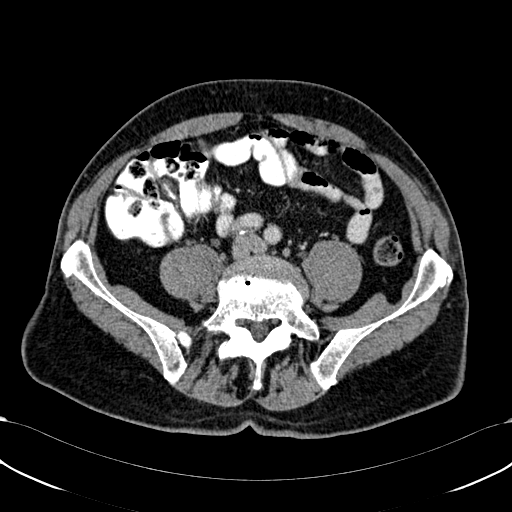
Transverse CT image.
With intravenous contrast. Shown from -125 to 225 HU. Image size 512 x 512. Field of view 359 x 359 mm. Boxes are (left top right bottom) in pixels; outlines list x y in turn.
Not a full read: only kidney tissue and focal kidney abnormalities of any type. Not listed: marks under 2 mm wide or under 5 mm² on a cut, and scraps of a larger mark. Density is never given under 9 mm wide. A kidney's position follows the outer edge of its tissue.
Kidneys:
No kidney is on this slice, which lies roughly 4 cm below the level of the kidneys.